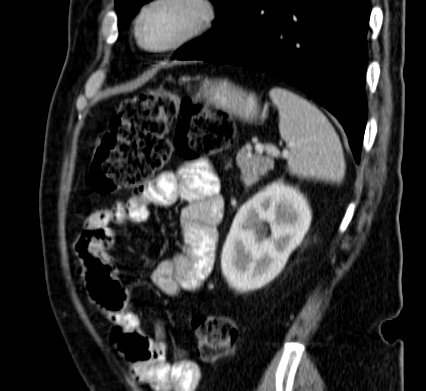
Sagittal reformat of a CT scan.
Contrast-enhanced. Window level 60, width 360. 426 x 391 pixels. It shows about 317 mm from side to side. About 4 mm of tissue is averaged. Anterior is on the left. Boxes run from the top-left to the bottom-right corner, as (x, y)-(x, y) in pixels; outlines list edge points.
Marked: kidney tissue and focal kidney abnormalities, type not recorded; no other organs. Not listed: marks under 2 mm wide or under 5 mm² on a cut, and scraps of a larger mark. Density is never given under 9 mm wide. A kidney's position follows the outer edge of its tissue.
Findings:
The left renal parenchyma is at (219, 179)-(313, 294).
No focal abnormality is marked in the left kidney on this image.